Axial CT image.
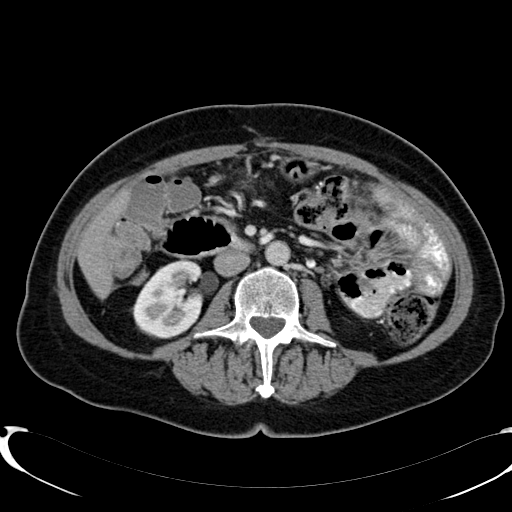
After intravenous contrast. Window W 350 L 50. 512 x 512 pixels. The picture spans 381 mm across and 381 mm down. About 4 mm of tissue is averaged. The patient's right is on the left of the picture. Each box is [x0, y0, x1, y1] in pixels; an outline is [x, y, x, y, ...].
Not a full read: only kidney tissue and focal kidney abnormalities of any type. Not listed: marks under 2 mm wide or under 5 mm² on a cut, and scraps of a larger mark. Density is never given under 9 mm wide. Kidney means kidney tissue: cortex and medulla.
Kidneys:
The right renal parenchyma is at [131, 259, 204, 341]. The left kidney ends at about this level.
No focal lesion is recorded in the right kidney on this cut.